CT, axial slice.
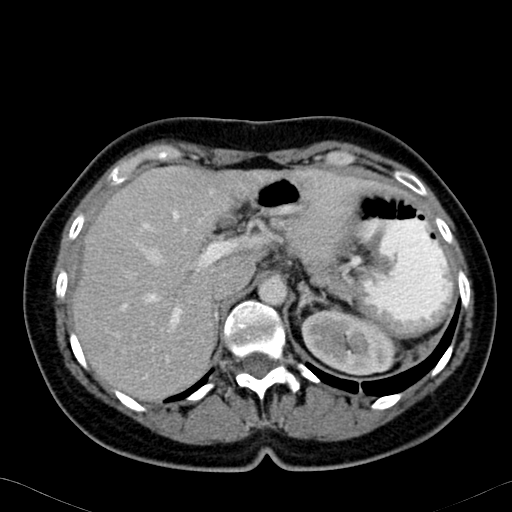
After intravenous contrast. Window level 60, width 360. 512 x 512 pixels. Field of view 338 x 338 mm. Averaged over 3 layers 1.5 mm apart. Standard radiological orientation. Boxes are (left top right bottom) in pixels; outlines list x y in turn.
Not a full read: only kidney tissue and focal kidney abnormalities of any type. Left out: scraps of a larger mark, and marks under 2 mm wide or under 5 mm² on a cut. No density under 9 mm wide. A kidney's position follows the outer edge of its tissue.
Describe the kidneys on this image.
The right kidney is not seen on this cut. Left kidney tissue: outline (333 311 354 316 366 323 373 325 385 334 393 343 395 349 395 357 392 367 384 372 375 372 370 375 354 375 327 365 312 354 303 338 303 323 308 317 315 313); the slice crosses its upper pole.
No focal abnormality is marked in the left kidney on this image.